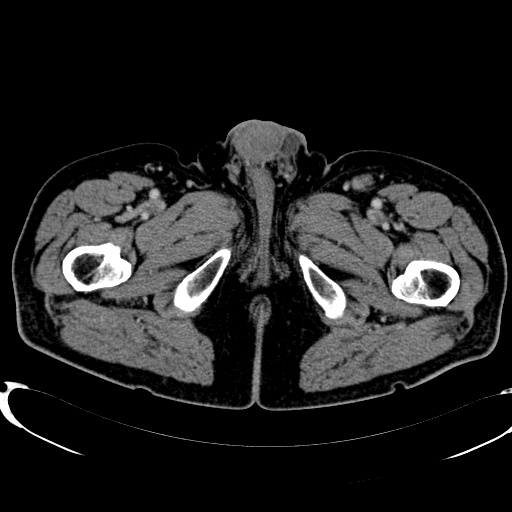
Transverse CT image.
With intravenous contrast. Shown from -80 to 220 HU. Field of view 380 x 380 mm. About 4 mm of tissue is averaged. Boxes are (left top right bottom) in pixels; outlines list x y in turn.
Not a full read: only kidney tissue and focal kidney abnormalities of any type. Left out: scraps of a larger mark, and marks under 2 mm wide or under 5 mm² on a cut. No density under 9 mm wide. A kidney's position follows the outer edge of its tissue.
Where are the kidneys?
This slice is roughly 21 cm below the level of the kidney and shows no kidney.
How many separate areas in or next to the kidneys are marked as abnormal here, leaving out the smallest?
None.